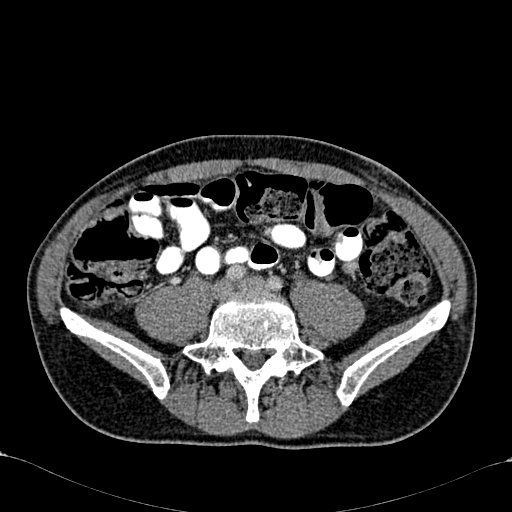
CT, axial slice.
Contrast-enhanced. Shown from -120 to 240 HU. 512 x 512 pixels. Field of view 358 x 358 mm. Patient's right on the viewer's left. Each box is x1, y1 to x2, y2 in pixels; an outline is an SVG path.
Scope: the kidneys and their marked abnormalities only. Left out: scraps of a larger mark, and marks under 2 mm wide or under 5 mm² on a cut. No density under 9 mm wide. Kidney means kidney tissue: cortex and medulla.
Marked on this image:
The slice lies below the level of the kidney, by roughly 3 cm; no kidney tissue is cut.